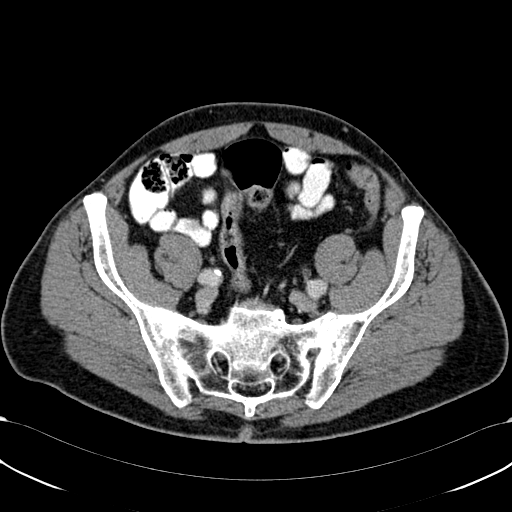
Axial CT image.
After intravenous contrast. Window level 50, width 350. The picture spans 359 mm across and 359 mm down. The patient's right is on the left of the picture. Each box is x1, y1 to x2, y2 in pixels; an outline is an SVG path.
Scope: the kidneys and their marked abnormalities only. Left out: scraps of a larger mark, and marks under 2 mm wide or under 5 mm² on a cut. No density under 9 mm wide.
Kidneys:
No kidney is on this slice, which lies roughly 8 cm below the level of the kidneys.